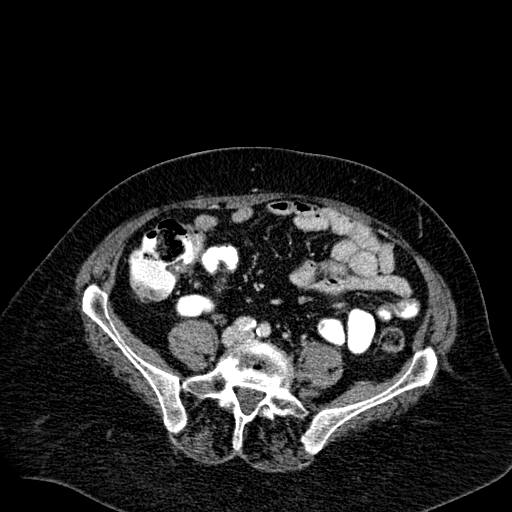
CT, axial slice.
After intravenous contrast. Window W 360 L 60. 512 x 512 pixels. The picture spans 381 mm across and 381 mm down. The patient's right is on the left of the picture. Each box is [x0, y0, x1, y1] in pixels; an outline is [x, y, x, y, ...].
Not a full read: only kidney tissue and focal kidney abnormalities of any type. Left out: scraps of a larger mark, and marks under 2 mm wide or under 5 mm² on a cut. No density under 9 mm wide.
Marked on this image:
The slice lies below the level of the kidneys, by about 4 cm; no kidney tissue is cut.